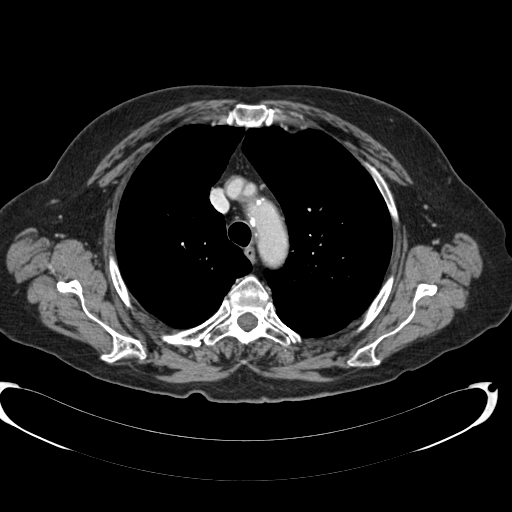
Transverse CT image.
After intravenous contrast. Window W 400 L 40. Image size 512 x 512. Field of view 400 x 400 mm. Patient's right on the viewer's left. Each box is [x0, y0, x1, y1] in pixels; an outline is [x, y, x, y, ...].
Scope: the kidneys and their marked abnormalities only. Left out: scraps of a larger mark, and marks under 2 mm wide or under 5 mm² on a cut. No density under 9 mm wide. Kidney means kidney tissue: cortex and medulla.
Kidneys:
This slice is about 23 cm above the level of the kidneys and shows no kidney.